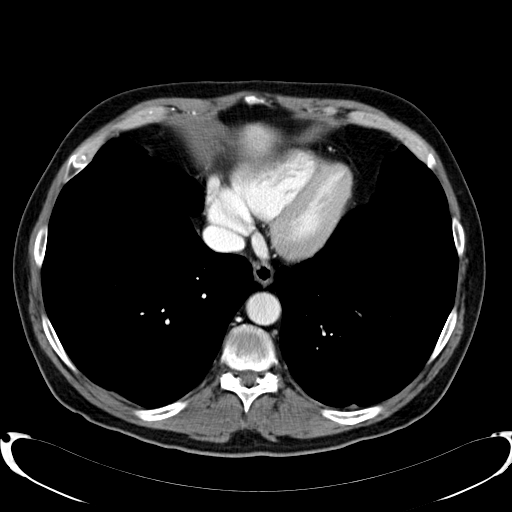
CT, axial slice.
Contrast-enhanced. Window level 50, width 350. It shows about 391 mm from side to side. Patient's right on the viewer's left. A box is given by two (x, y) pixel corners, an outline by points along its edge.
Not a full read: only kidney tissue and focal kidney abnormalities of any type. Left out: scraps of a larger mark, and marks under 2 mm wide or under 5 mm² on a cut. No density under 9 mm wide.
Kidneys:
The slice lies above the level of the kidney, by about 9 cm; no kidney tissue is cut.